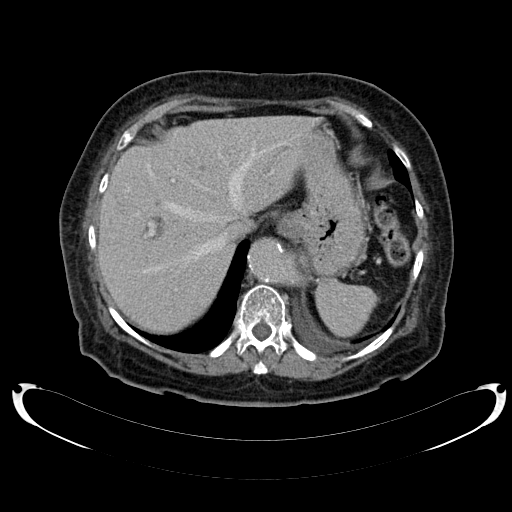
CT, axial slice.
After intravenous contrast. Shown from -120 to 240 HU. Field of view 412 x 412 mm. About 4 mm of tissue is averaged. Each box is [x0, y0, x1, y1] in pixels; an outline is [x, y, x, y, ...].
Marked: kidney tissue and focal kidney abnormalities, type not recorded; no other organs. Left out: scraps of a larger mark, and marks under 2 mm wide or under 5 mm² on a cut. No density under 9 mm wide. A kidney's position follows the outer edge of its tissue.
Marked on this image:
This slice is about 3 cm above the level of the kidneys and shows no kidney.